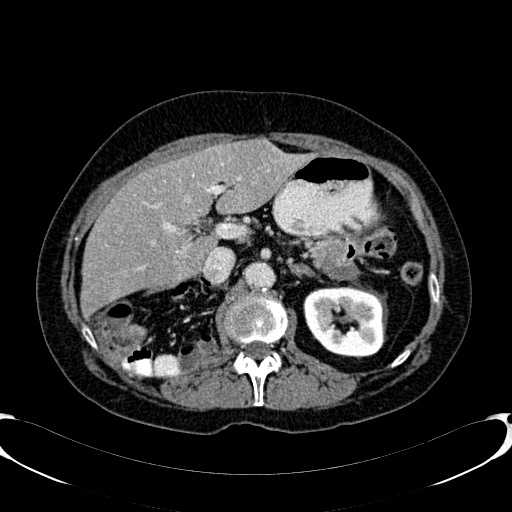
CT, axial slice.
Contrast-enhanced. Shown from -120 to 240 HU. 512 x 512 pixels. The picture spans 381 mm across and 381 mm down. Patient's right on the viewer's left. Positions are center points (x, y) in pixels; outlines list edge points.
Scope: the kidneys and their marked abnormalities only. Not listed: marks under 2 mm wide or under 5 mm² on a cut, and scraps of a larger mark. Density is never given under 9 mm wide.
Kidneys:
The right kidney is absent. Left kidney tissue: outline (339, 288) (357, 289) (361, 290) (362, 292) (370, 293) (378, 298) (380, 303) (382, 304) (384, 341) (382, 347) (374, 355) (358, 357) (340, 355) (339, 353) (329, 351) (314, 337) (313, 333) (310, 331) (305, 316) (306, 298) (310, 293) (315, 292) (316, 290), cut through its upper pole.
The left kidney shows no marked focal abnormality here.